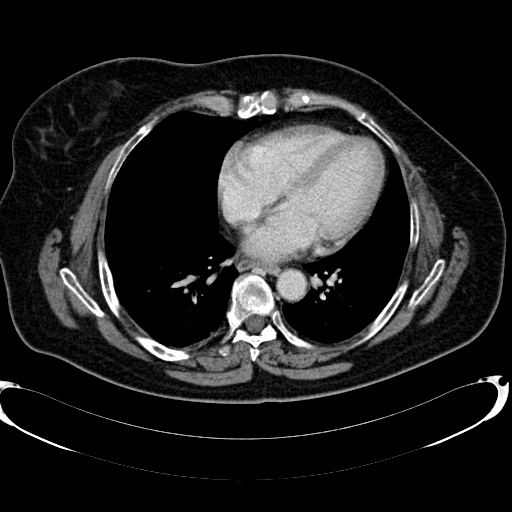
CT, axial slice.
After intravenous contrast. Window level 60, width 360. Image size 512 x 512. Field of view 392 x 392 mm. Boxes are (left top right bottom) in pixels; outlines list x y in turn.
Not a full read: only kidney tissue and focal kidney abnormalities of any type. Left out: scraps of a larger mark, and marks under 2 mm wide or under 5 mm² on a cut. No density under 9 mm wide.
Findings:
This slice is roughly 9 cm above the level of the kidneys and shows no kidney.